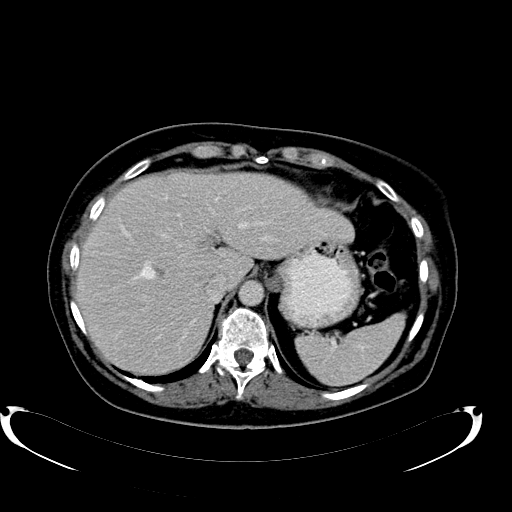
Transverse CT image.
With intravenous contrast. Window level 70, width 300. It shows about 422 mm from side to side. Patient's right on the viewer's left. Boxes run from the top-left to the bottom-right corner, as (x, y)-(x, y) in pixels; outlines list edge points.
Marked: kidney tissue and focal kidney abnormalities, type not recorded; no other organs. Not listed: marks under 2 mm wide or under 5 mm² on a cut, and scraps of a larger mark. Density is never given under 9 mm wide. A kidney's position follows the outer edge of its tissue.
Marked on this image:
This slice is less than 3 cm above the level of the kidneys and shows no kidney.